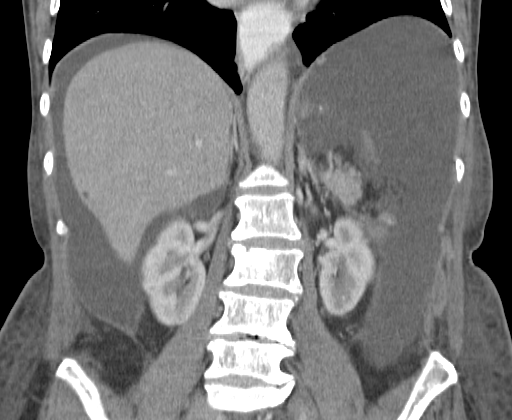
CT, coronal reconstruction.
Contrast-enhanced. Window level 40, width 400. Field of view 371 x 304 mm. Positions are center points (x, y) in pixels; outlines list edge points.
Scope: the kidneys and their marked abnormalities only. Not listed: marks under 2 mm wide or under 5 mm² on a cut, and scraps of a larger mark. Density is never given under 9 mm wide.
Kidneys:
Right kidney tissue: outline (174, 221) (184, 221) (191, 226) (193, 230) (196, 247) (200, 253) (200, 260) (204, 265) (206, 271) (206, 282) (200, 301) (192, 317) (183, 327) (176, 327) (171, 329) (163, 325) (157, 319) (153, 311) (149, 296) (145, 291) (143, 285) (143, 263) (145, 256) (155, 244) (160, 233). Left kidney tissue: outline (343, 218) (357, 222) (370, 247) (374, 262) (368, 287) (362, 294) (356, 306) (347, 316) (335, 317) (329, 312) (323, 303) (320, 288) (320, 268) (321, 258) (323, 255) (328, 250) (334, 248) (337, 243) (337, 240) (334, 237) (334, 234) (337, 223).
No abnormality is recorded in either kidney on this cut.